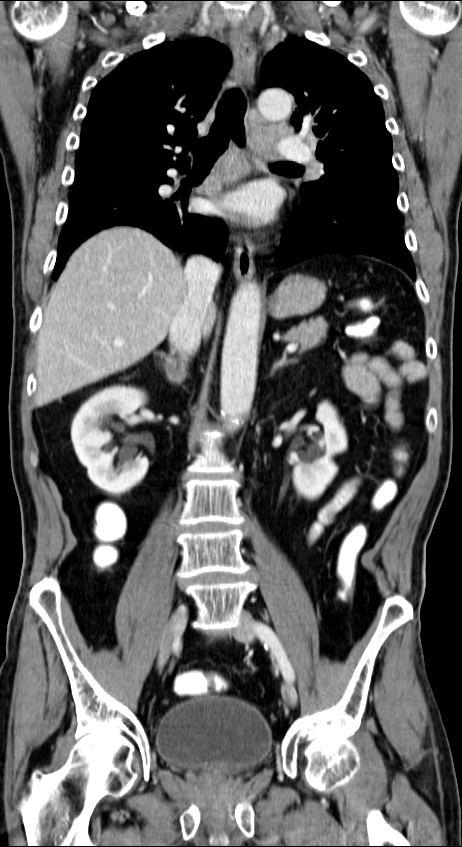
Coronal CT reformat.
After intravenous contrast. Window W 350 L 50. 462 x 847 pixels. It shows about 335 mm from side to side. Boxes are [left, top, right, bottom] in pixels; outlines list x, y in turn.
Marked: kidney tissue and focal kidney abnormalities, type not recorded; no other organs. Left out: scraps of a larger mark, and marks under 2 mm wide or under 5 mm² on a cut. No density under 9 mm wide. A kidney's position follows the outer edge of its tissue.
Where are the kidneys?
Right kidney tissue: [69, 385, 151, 497]. Left kidney [290, 401, 349, 502].
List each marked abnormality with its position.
No lesion is recorded in either kidney on this cut.